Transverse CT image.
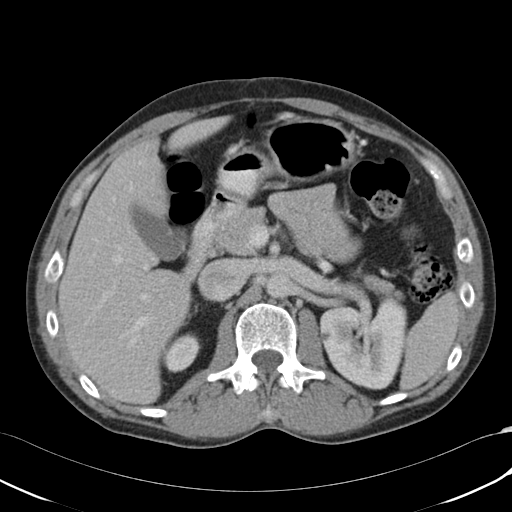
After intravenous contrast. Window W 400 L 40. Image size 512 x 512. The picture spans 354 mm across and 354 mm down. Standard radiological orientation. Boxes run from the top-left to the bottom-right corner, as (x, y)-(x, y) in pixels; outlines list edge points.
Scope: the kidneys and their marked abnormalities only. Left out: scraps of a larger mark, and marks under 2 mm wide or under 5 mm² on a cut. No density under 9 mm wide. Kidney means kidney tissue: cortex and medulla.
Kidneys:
Right kidney tissue: outline (186, 336) (193, 337) (196, 339) (198, 344) (197, 355) (194, 361) (187, 367) (181, 370) (174, 371) (168, 368) (166, 365) (165, 355) (173, 343), cut through its upper pole. Left kidney tissue: outline (387, 299) (393, 299) (404, 307) (407, 311) (407, 329) (404, 341) (404, 352) (396, 374) (389, 385) (386, 388) (380, 390) (372, 390) (365, 388) (361, 385) (358, 385) (344, 377) (334, 366) (324, 346) (325, 338) (329, 335) (326, 333) (322, 332) (320, 320) (326, 312) (332, 310) (330, 309) (350, 307) (351, 309) (355, 310) (359, 314) (360, 321) (358, 327) (356, 328) (355, 326) (353, 331) (354, 337) (358, 341) (360, 349) (364, 353) (369, 353) (372, 349) (372, 345) (370, 343) (369, 337) (370, 325) (376, 317) (380, 305) (383, 301), at the level of its upper pole.
Focal lesion of the left kidney, medial part, 0.5 x 0.4 cm, at (320, 332)-(330, 340).
The right kidney shows no marked focal lesion here.